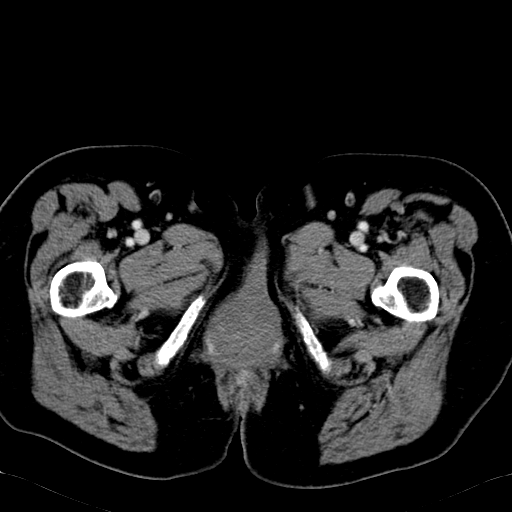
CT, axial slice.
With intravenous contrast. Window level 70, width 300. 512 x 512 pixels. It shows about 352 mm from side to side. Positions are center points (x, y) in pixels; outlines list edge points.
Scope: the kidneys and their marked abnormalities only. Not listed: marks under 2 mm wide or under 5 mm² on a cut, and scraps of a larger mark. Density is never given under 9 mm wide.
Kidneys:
This slice is roughly 22 cm below the level of the kidney and shows no kidney.